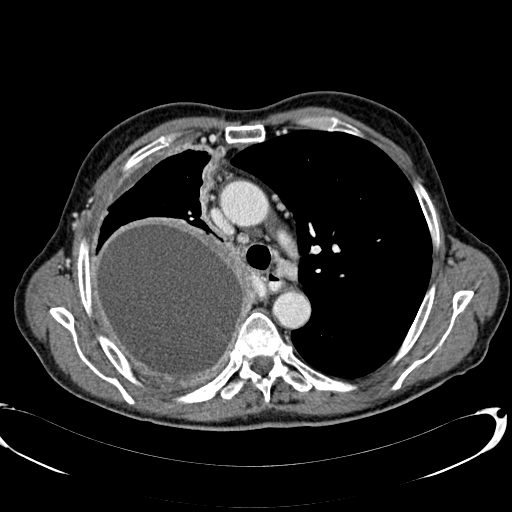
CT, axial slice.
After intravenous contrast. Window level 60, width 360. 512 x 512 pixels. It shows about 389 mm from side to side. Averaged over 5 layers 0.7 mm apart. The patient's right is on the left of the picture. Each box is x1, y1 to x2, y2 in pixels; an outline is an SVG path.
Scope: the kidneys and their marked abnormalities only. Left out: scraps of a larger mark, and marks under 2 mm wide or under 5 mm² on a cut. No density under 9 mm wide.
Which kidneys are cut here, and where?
This slice is roughly 18 cm above the level of the kidney and shows no kidney.
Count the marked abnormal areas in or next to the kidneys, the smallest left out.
None.